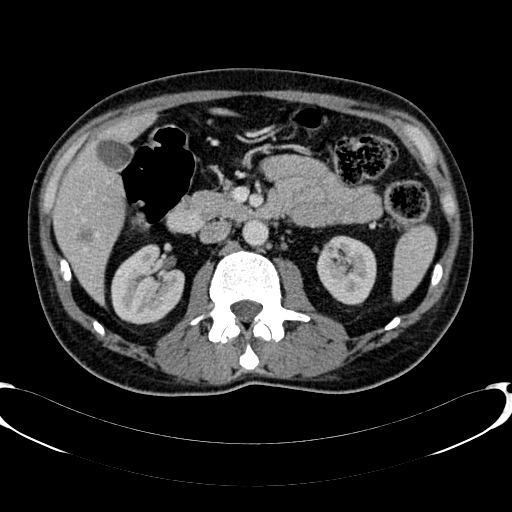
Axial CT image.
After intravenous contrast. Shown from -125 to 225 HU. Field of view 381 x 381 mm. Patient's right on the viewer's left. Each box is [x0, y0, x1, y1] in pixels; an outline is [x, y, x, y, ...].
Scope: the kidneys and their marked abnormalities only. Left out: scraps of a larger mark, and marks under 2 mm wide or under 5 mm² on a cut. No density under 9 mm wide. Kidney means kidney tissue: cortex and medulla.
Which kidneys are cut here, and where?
The right renal parenchyma is at [109, 244, 187, 326], at the level of its interpolar region. Left kidney [315, 234, 378, 307].
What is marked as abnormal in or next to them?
No abnormality is recorded in either kidney on this cut.